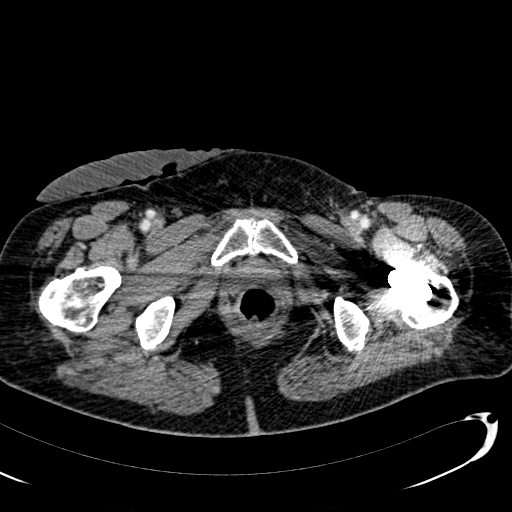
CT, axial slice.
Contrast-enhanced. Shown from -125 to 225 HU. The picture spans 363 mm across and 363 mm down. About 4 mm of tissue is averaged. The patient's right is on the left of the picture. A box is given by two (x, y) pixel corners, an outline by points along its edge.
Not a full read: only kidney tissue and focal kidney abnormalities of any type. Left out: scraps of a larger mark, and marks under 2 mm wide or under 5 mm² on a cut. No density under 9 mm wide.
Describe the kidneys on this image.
No kidney is on this slice, which lies about 16 cm below the level of the kidneys.